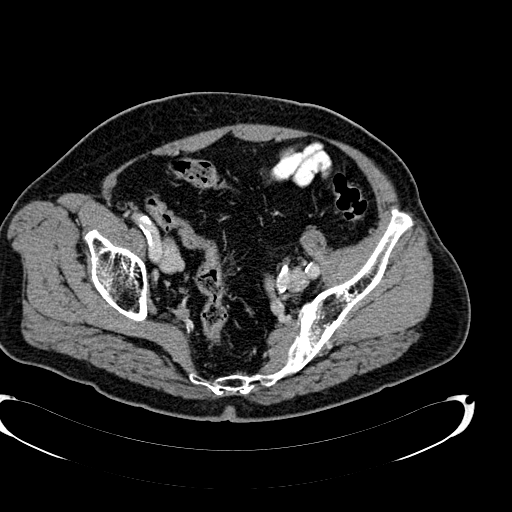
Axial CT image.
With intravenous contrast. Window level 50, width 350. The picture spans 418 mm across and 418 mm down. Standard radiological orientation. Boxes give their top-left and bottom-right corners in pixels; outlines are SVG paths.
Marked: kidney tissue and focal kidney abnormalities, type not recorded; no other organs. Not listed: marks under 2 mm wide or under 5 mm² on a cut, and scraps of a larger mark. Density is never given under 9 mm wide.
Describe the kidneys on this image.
No kidney is on this slice, which lies about 10 cm below the level of the kidneys.